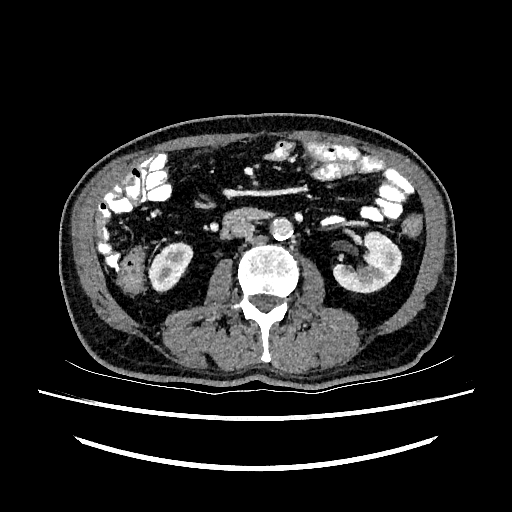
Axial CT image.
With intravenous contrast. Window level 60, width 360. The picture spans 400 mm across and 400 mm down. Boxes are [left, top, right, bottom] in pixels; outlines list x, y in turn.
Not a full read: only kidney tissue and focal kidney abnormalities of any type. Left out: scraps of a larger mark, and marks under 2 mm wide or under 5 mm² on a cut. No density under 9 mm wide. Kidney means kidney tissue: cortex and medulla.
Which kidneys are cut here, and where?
The right renal parenchyma is at [148, 241, 194, 293], cut through its lower pole. The left renal parenchyma is at [331, 229, 404, 296], cut through its interpolar region.
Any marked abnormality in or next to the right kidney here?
No. No focal abnormality is recorded in the right kidney on this cut.
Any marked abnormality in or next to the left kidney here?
No. No focal abnormality is marked in the left kidney on this image.